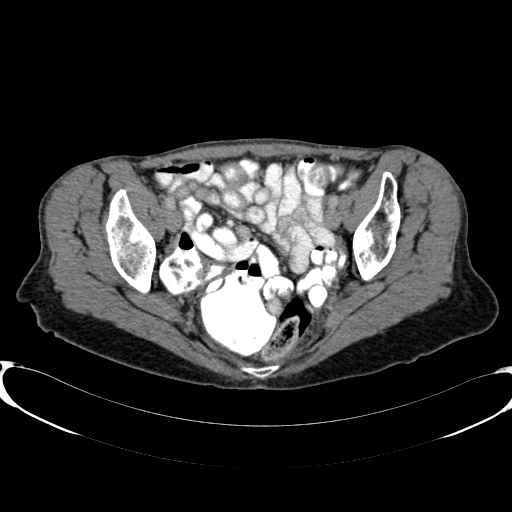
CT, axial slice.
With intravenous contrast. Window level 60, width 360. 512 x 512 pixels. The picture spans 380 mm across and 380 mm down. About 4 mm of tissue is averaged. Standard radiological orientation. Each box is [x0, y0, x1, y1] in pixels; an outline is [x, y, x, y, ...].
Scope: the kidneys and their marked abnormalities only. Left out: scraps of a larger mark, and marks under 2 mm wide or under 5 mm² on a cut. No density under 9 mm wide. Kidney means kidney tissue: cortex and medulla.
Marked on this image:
This slice is about 11 cm below the level of the kidneys and shows no kidney.